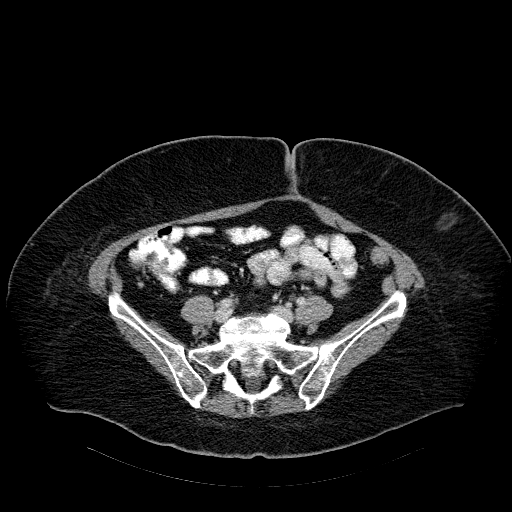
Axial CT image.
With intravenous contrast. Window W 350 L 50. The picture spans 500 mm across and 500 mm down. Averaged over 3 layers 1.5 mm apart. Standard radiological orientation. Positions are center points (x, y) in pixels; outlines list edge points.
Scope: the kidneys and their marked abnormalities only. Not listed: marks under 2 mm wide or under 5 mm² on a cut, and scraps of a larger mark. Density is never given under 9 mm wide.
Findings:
No kidney is on this slice, which lies about 9 cm below the level of the kidneys.